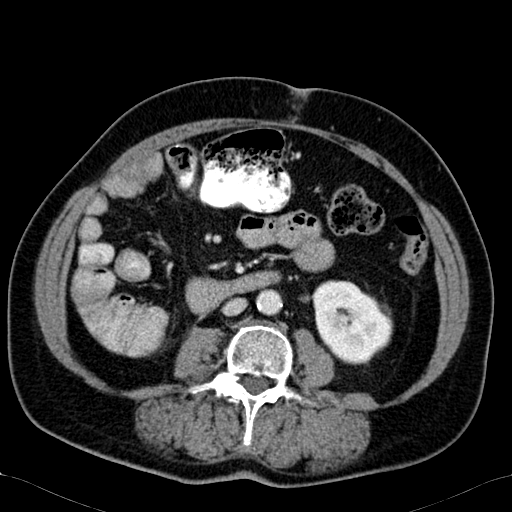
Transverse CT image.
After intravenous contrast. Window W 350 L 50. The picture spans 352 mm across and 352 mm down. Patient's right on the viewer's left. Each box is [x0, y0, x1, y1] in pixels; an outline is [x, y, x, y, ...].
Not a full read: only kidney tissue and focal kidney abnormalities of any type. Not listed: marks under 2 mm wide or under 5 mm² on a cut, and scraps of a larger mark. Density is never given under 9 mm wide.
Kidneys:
The right kidney is not seen on this cut. The left renal parenchyma is at [312, 280, 394, 365]; the slice crosses its lower pole.
No focal lesion is recorded in the left kidney on this cut.